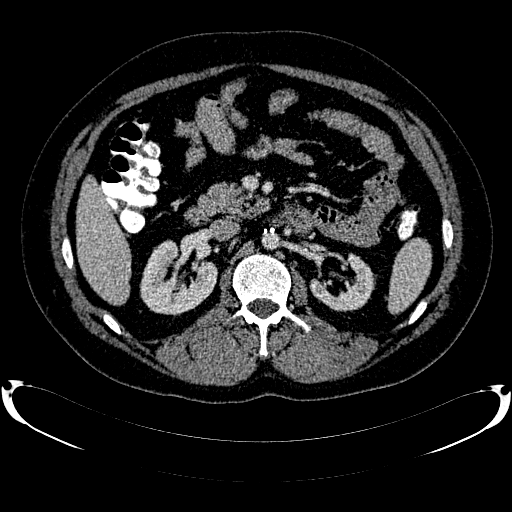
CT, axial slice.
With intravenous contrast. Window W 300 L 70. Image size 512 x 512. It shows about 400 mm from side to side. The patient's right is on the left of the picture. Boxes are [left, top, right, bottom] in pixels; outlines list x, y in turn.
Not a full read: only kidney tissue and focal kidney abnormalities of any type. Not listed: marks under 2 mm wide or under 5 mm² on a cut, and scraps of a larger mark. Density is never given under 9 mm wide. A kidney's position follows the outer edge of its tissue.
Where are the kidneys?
Right kidney tissue: outline [166, 241, 172, 241, 177, 246, 177, 256, 170, 263, 165, 275, 165, 281, 173, 285, 173, 290, 175, 292, 181, 291, 183, 288, 187, 288, 191, 284, 193, 280, 197, 277, 198, 268, 200, 267, 202, 262, 210, 262, 218, 270, 218, 279, 216, 280, 214, 288, 212, 289, 209, 296, 191, 310, 184, 311, 179, 315, 160, 314, 159, 312, 151, 310, 143, 301, 141, 294, 143, 271, 146, 268, 147, 262, 150, 259, 152, 252, 155, 250, 155, 248]. Left kidney tissue: outline [348, 255, 355, 255, 360, 257, 369, 266, 372, 275, 374, 276, 374, 289, 372, 290, 369, 301, 366, 303, 364, 307, 352, 311, 338, 311, 325, 305, 322, 301, 320, 301, 312, 293, 311, 283, 312, 280, 319, 280, 326, 290, 333, 294, 334, 296, 337, 296, 338, 294, 345, 292, 347, 290, 348, 285, 351, 285, 356, 281, 355, 271, 348, 265]; the slice crosses its middle third.
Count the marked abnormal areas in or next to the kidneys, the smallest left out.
None.
No focal lesion is recorded in either kidney on this cut.